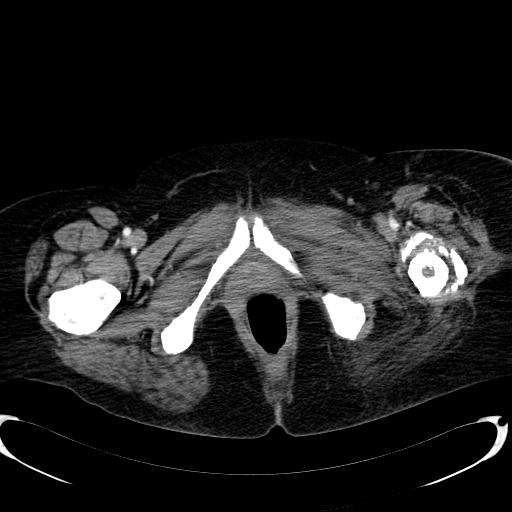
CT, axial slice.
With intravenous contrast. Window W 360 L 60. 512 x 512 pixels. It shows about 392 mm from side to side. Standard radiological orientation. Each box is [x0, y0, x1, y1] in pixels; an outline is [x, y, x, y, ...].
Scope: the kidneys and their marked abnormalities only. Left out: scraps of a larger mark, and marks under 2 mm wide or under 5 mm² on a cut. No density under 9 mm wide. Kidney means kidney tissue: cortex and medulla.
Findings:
This slice is about 23 cm below the level of the kidneys and shows no kidney.